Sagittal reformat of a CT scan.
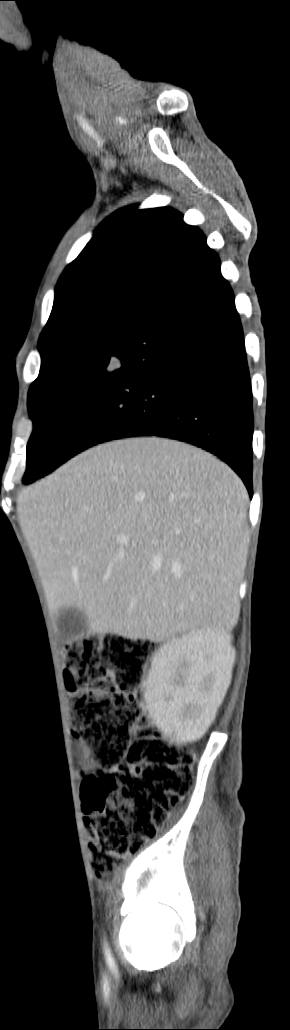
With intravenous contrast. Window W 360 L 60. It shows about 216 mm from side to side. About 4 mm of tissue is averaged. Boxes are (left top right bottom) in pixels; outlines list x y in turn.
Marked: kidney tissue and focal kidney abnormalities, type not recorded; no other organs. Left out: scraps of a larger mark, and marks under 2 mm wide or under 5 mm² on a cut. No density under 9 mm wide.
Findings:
The right renal parenchyma is at (143 626 237 745).
No lesion is recorded in the right kidney on this cut.